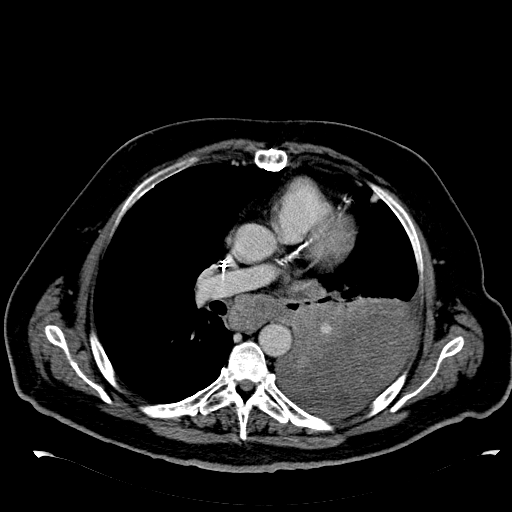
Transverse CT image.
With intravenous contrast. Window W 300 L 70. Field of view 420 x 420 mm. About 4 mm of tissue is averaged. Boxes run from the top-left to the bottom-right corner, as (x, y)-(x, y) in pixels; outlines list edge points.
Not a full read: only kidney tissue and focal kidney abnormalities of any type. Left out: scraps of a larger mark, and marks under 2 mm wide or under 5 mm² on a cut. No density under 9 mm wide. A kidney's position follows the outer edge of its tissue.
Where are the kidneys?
The slice lies above the level of the kidneys, by roughly 16 cm; no kidney tissue is cut.
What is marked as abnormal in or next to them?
None.